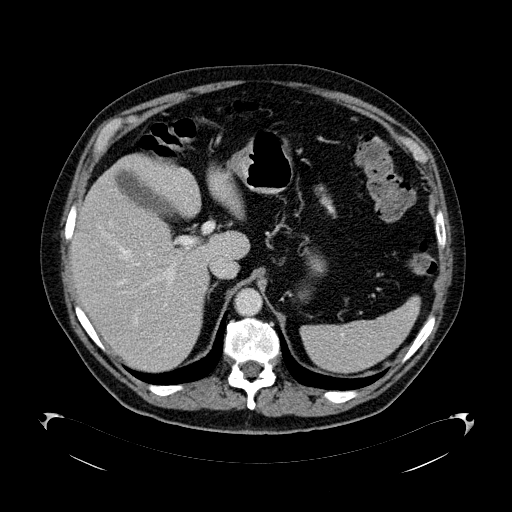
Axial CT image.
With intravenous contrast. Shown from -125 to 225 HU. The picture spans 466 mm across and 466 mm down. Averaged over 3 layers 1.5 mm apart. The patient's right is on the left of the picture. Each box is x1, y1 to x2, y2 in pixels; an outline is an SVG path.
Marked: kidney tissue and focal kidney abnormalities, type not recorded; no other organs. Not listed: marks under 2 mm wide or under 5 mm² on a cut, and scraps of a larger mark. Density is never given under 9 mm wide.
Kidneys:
No kidney is on this slice, which lies roughly 4 cm above the level of the kidneys.